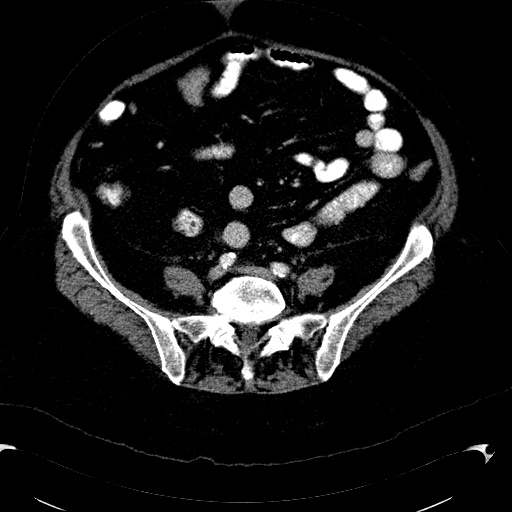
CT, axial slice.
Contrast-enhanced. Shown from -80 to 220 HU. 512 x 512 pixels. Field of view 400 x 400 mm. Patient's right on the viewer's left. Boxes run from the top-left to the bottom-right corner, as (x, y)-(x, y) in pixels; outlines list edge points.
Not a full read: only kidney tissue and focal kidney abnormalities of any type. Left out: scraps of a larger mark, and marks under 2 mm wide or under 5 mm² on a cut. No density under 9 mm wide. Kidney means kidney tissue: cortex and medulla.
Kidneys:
The slice lies below the level of the kidneys, by roughly 5 cm; no kidney tissue is cut.